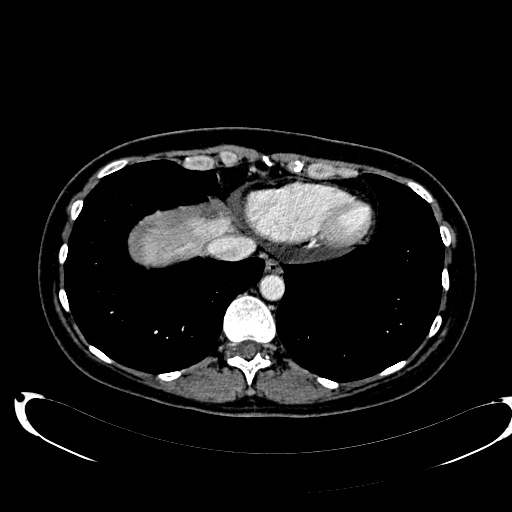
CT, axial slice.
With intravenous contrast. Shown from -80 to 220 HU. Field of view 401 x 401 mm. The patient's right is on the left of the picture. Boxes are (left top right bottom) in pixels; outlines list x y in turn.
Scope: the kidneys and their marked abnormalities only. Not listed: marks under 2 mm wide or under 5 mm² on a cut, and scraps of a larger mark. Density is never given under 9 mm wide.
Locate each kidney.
No kidney is on this slice, which lies roughly 5 cm above the level of the kidneys.
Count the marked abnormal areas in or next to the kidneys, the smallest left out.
None.